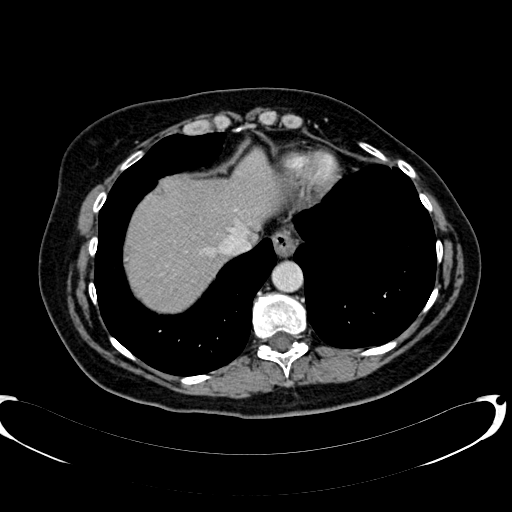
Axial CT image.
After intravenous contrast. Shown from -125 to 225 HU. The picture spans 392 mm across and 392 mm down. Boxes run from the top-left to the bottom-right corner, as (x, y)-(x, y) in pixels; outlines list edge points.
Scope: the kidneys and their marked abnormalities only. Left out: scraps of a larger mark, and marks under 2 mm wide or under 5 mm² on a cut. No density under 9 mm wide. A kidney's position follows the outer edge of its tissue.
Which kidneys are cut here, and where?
This slice is roughly 4 cm above the level of the kidneys and shows no kidney.
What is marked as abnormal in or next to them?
None.